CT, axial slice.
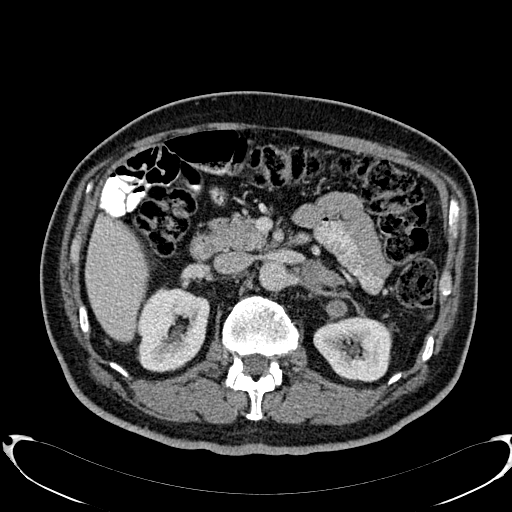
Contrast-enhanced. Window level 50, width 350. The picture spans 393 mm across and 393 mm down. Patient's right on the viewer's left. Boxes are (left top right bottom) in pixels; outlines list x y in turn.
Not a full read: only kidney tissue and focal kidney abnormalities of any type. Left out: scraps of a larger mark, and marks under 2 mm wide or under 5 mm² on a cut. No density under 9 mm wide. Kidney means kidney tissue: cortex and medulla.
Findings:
Right kidney tissue: (136 287 212 373). Left kidney (312 316 393 383); the slice crosses its upper third.
No focal abnormality is marked in either kidney on this image.